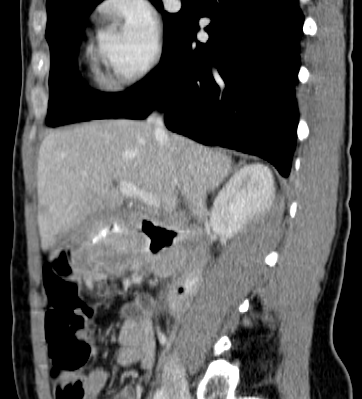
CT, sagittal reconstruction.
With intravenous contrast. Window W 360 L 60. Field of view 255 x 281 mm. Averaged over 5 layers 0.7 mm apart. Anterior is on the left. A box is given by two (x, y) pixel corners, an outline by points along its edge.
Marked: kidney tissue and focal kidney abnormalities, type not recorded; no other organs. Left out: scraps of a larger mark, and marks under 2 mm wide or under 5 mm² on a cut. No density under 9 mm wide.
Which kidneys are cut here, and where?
The right renal parenchyma is at (208, 160)-(277, 237).
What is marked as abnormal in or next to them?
None to list on this cut.